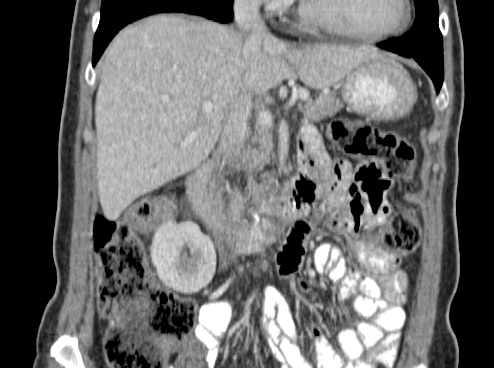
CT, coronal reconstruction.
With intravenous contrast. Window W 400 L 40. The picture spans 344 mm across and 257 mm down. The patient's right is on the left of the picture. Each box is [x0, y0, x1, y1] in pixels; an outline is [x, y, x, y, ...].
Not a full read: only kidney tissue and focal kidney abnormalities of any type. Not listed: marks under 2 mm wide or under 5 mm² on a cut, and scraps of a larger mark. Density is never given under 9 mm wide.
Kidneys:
Right kidney tissue: outline [162, 217, 172, 220, 177, 225, 182, 222, 194, 222, 198, 226, 203, 235, 205, 237, 208, 237, 213, 243, 216, 254, 216, 267, 214, 277, 209, 281, 205, 288, 197, 293, 193, 293, 189, 295, 187, 293, 181, 293, 171, 286, 166, 286, 161, 277, 158, 275, 156, 268, 153, 264, 152, 241, 156, 231, 162, 223]. No left kidney on this image.
The right kidney shows no marked focal abnormality here.